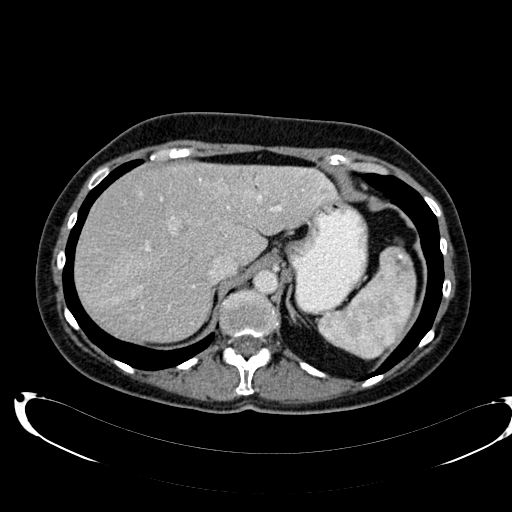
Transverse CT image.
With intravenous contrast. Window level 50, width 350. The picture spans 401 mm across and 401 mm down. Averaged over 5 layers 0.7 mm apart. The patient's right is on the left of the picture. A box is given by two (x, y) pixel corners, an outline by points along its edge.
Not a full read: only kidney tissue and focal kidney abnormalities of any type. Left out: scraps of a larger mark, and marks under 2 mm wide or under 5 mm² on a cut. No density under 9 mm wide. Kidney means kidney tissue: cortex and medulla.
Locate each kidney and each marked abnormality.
This slice is less than 3 cm above the level of the kidneys and shows no kidney.